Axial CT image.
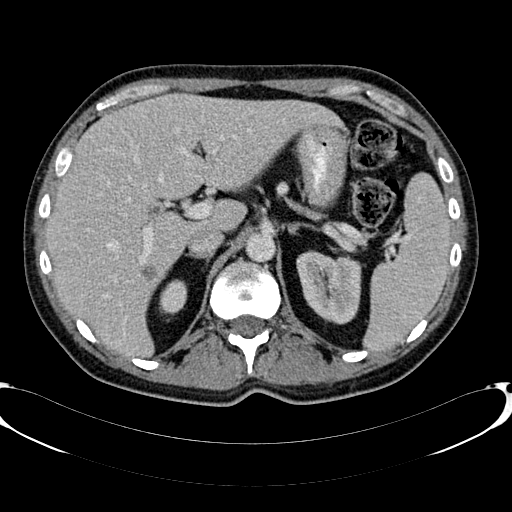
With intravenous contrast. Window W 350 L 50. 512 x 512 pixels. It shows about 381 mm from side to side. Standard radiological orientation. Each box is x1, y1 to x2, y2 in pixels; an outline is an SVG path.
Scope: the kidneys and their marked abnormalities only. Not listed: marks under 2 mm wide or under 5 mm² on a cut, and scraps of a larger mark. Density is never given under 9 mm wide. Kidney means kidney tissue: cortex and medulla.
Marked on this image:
Right kidney tissue: x1=158 y1=279 x2=189 y2=315, cut through its upper third. The left renal parenchyma is at x1=294 y1=249 x2=362 y2=326, cut through its upper third.
No lesion is recorded in either kidney on this cut.